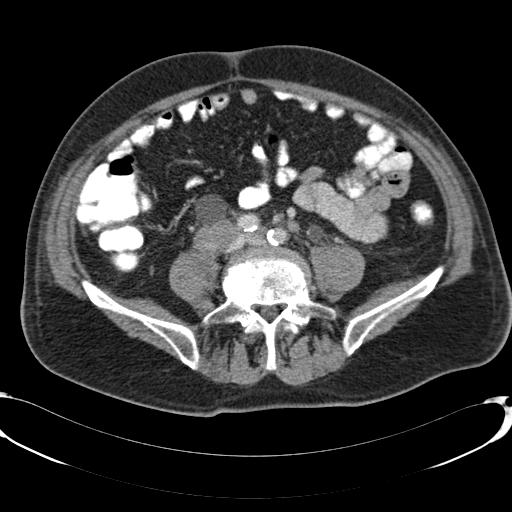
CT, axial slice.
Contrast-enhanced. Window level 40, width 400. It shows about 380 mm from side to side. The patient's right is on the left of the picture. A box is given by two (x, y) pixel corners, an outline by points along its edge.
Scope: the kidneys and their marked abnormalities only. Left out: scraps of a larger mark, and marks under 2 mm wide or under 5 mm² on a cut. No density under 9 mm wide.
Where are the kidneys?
The slice lies below the level of the kidneys, by about 4 cm; no kidney tissue is cut.
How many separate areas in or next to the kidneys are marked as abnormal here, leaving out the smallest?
None.